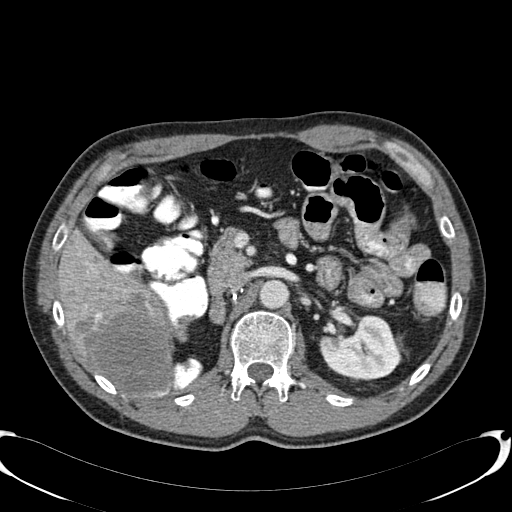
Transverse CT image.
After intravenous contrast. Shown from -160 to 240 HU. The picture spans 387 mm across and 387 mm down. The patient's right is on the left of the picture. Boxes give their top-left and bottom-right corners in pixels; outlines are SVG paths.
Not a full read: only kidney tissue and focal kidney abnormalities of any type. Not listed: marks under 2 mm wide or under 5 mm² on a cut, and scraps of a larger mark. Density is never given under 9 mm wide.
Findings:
The right renal fossa holds no kidney. Left kidney tissue: outline M365 316H376L377 318L385 320L388 323L390 330L392 331L394 340L396 341L398 351L401 355L400 364L393 370V372L387 374L384 377L373 378L372 380L348 377L344 376L343 374L337 373L324 360L323 354L321 353L320 349L321 339L323 337H331V341L336 347H337L339 345L340 340L348 339L349 337L354 336L357 328L359 327L360 320Z, cut through its mid portion.
Left renal lesion, at x1=329 y1=336 x2=341 y2=348; only its edge is cut here.